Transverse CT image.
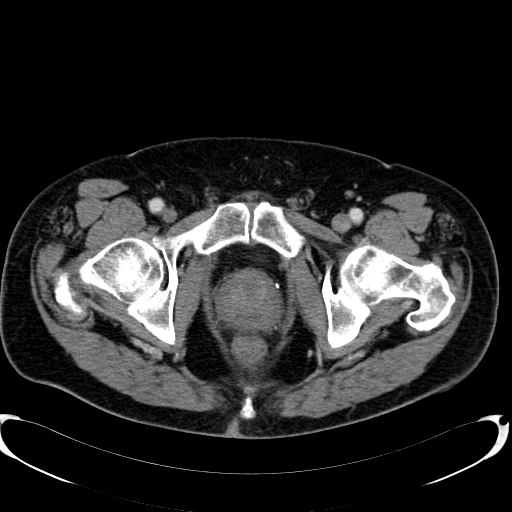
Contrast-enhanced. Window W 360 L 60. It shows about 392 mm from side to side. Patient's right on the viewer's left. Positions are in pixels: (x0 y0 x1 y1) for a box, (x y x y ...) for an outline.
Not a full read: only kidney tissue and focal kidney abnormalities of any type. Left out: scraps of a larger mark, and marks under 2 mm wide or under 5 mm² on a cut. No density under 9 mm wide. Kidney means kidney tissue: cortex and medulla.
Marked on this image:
No kidney is on this slice, which lies about 16 cm below the level of the kidneys.